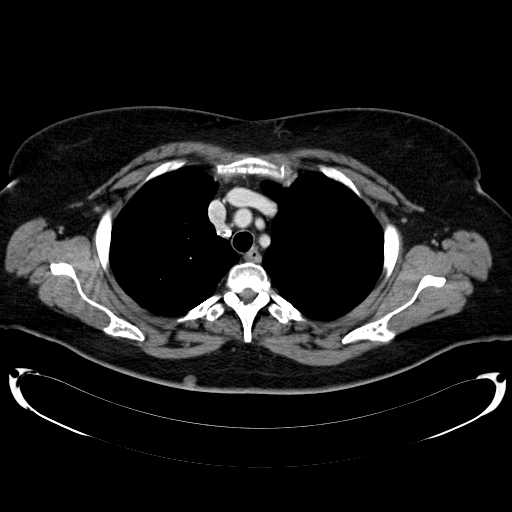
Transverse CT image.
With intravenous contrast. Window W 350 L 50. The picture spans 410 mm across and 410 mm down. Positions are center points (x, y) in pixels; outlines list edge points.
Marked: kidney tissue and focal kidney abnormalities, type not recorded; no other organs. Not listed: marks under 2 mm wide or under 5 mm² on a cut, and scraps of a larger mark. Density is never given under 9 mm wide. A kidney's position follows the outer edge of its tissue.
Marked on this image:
This slice is about 28 cm above the level of the kidney and shows no kidney.